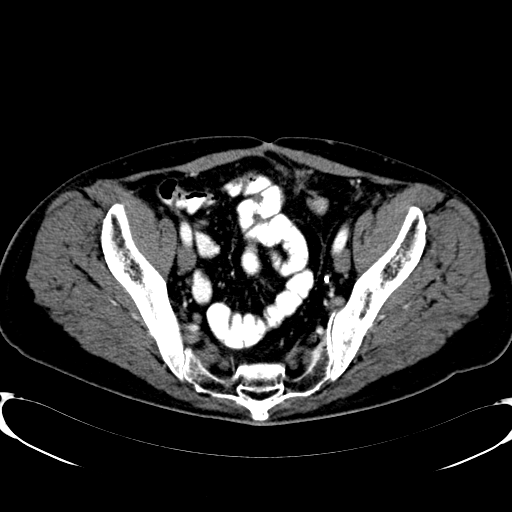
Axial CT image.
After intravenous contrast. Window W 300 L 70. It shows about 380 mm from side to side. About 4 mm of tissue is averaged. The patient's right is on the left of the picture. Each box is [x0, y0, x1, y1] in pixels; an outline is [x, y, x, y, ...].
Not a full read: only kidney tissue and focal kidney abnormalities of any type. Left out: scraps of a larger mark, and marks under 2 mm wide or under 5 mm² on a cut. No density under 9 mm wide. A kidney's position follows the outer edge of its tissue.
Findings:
The slice lies below the level of the kidneys, by about 14 cm; no kidney tissue is cut.